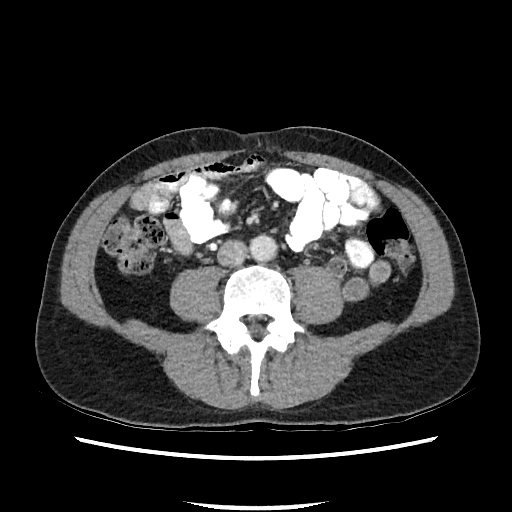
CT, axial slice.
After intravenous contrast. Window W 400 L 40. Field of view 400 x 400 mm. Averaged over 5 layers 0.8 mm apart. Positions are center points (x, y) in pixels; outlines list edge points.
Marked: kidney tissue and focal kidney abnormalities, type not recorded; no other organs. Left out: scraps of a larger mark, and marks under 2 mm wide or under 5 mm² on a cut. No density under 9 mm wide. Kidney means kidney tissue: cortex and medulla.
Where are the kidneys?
This slice is roughly 3 cm below the level of the kidneys and shows no kidney.
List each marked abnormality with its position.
None.